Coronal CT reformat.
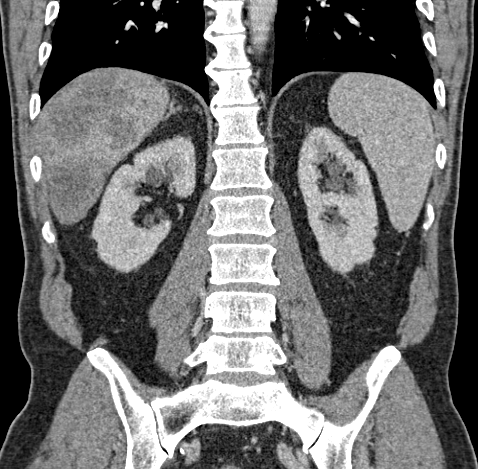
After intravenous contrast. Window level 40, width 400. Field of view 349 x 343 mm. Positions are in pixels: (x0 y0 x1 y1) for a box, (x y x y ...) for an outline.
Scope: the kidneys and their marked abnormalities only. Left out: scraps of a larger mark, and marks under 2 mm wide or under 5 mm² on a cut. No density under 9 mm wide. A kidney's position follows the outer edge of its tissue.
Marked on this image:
Right kidney tissue: outline (177 138 185 138 193 145 194 157 196 159 196 182 194 185 193 192 188 196 178 195 172 182 172 177 168 173 167 165 164 167 164 171 160 169 149 169 146 172 145 182 141 183 135 191 140 199 140 205 133 216 134 223 137 227 141 229 147 229 155 227 168 220 170 222 170 227 168 229 166 236 147 263 140 269 135 270 133 272 119 272 101 259 97 249 98 243 92 236 92 228 95 223 95 220 100 213 104 194 112 178 123 165 132 164 134 162 134 158 146 149 162 144 164 142 172 141). Left kidney tissue: (296 124 380 277).
1.7 x 1.4 cm focal lesion of the right kidney, at (144 168 169 188); about 15 HU inside, near water density.
No focal abnormality is marked in the left kidney on this image.